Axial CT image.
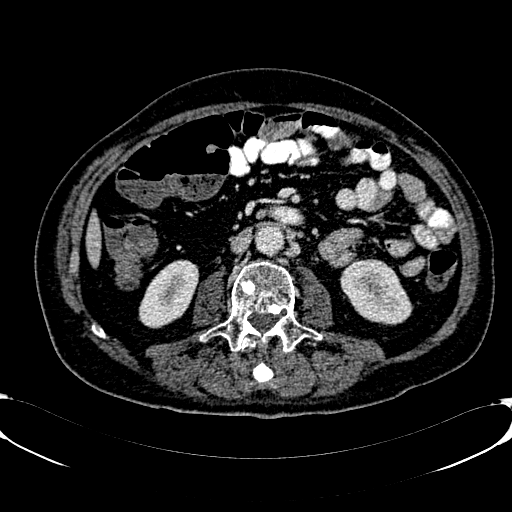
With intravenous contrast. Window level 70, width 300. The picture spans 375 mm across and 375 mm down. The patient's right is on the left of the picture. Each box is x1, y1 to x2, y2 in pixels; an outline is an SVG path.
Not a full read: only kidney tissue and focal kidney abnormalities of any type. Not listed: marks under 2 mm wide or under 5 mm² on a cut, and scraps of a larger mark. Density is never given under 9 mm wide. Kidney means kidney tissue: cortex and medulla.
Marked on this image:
Right kidney tissue: x1=137 y1=259 x2=201 y2=330, cut through its lower pole. Left kidney x1=338 y1=258 x2=413 y2=327, at the level of its lower pole.
No abnormality is recorded in either kidney on this cut.